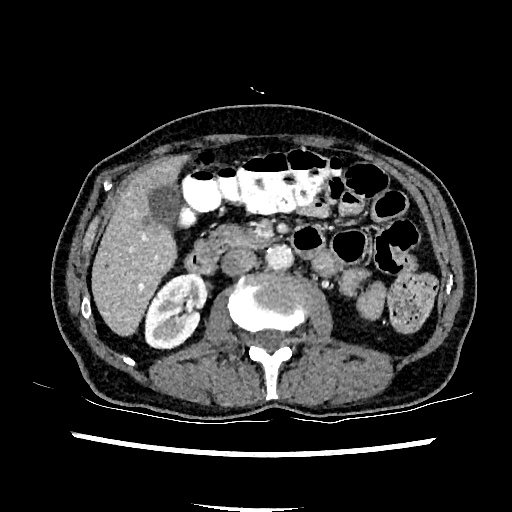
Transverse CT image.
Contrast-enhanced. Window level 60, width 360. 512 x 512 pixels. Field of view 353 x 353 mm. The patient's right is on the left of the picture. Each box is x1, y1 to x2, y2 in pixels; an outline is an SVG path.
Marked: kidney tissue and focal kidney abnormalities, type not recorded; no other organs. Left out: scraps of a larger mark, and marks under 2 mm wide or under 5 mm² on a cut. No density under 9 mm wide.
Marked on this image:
Right kidney x1=143 y1=272 x2=209 y2=351. This cut lies at the very end of the left kidney.